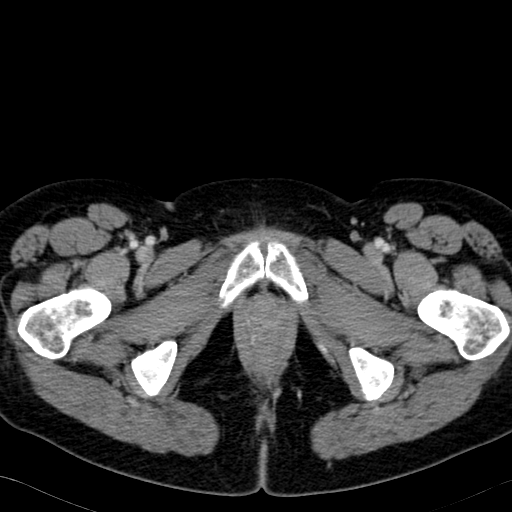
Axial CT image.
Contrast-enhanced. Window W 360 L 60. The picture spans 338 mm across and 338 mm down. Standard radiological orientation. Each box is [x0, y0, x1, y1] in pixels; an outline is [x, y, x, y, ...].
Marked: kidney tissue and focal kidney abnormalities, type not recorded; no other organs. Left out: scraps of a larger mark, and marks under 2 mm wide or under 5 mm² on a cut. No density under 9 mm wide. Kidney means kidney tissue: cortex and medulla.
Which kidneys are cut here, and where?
This slice is about 20 cm below the level of the kidneys and shows no kidney.
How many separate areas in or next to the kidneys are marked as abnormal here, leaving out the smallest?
None.